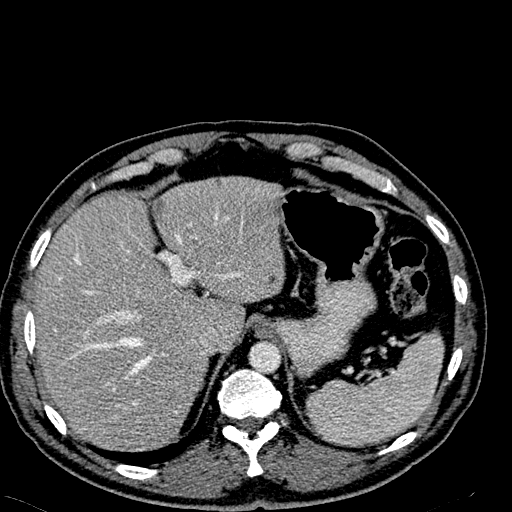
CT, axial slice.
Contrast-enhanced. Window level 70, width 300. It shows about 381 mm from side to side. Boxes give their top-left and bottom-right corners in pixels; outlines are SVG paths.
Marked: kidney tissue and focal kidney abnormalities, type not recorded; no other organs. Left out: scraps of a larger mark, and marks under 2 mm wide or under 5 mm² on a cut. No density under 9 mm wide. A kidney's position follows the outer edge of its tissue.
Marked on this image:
This slice is about 3 cm above the level of the kidneys and shows no kidney.